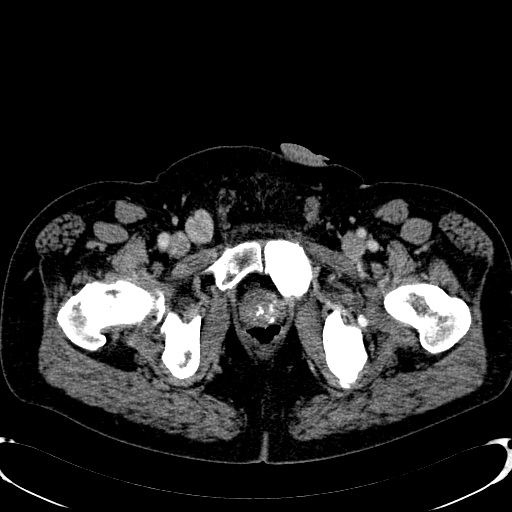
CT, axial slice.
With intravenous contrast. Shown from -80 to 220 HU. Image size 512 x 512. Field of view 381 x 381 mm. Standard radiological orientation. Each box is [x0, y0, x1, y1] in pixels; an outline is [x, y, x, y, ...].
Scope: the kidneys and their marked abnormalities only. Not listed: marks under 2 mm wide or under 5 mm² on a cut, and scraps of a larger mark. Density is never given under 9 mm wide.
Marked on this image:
The slice lies below the level of the kidneys, by about 20 cm; no kidney tissue is cut.